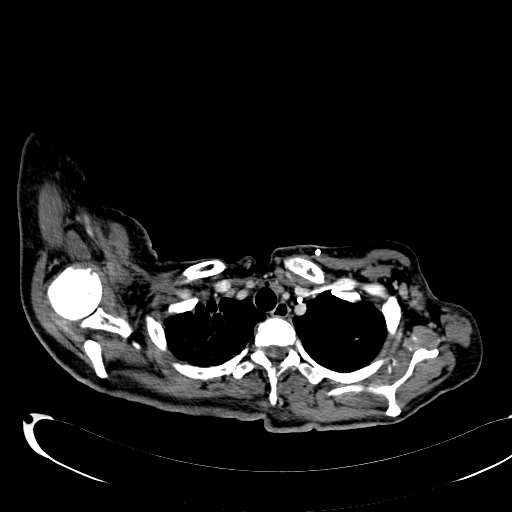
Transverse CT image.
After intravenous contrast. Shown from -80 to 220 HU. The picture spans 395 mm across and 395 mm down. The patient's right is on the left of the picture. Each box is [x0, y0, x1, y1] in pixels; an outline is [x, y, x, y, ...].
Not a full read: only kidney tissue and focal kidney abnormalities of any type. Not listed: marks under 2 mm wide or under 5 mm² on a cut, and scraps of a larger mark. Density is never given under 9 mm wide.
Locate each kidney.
The slice lies above the level of the kidneys, by about 19 cm; no kidney tissue is cut.
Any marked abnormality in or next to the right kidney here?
No.
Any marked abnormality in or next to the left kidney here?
No.